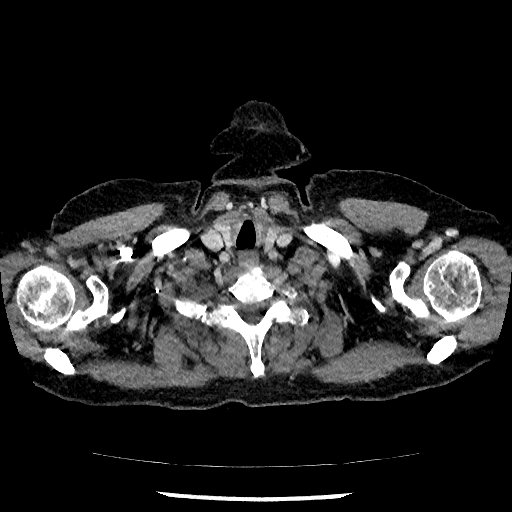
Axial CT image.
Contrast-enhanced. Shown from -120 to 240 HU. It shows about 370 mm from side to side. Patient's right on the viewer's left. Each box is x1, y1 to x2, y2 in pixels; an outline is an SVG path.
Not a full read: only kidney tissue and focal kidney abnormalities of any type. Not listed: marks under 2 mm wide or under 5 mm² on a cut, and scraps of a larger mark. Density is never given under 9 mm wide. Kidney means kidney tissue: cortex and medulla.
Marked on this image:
No kidney is on this slice, which lies roughly 27 cm above the level of the kidneys.